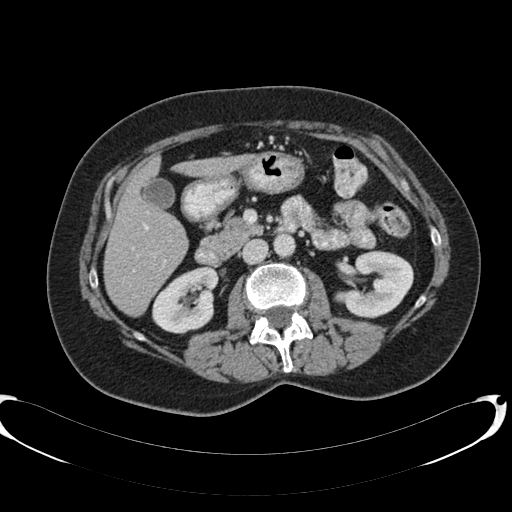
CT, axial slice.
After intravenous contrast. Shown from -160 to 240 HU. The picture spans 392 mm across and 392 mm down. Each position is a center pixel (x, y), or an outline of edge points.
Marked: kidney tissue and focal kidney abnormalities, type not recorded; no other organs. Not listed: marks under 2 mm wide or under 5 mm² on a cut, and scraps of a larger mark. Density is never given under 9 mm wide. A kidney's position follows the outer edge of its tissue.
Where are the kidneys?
Right kidney tissue: outline (201, 268) (209, 268) (214, 270) (218, 278) (216, 287) (210, 290) (212, 291) (213, 295) (213, 315) (208, 323) (200, 329) (186, 330) (182, 333) (170, 332) (169, 330) (165, 330) (159, 327) (153, 319) (152, 310) (158, 295) (176, 278) (182, 276) (185, 273) (191, 272) (192, 270). Left kidney tissue: outline (371, 252) (392, 253) (393, 255) (396, 255) (404, 259) (407, 263) (409, 263) (411, 268) (413, 269) (413, 285) (410, 288) (408, 294) (401, 301) (401, 303) (392, 311) (376, 317) (362, 317) (354, 315) (352, 312) (347, 310) (345, 305) (341, 302) (338, 302) (334, 298) (334, 295) (337, 293) (345, 293) (346, 291) (353, 290) (358, 290) (364, 294) (369, 294) (374, 292) (375, 281) (379, 280) (383, 277) (376, 272) (367, 274) (360, 273) (357, 268) (357, 260) (359, 257); the slice crosses its middle third.
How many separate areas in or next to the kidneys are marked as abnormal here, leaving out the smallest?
None.
No focal abnormality is marked in either kidney on this image.